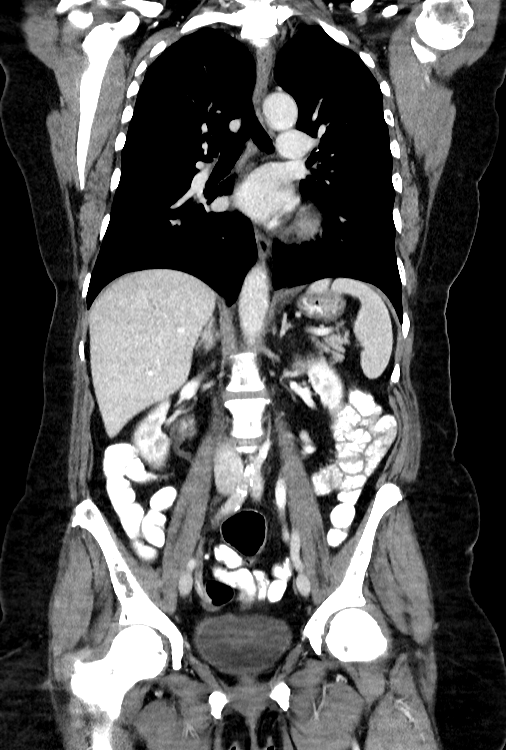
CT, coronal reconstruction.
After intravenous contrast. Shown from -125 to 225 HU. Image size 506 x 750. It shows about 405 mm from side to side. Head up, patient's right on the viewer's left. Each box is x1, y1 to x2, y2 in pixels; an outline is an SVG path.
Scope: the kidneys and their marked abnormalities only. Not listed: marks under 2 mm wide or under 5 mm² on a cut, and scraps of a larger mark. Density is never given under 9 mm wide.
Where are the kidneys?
Right kidney tissue: outline M165 400L170 402V406L166 413V420L161 426V431L169 441V450L166 455L165 461L157 467L150 465L135 450L133 439L137 431V428L142 424L144 417L148 415L156 405Z. Left kidney tissue: outline M312 360L324 361L330 366L333 372L340 379L341 391L343 393V397L336 409L334 410L328 409L323 404L320 396L315 391L310 381L308 371L305 369L302 371L297 370V365L299 363Z.
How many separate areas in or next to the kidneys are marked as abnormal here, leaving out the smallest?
None.
No focal abnormality is marked in either kidney on this image.